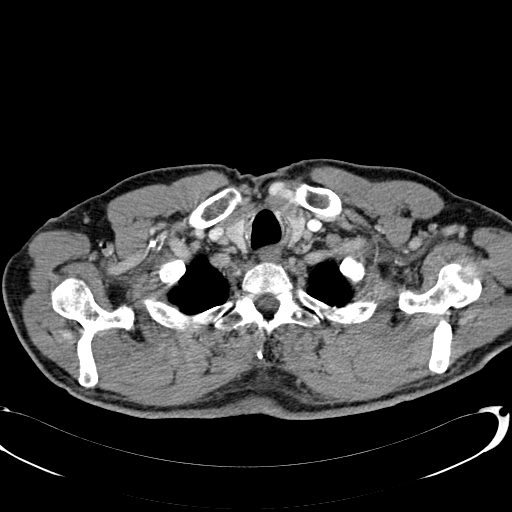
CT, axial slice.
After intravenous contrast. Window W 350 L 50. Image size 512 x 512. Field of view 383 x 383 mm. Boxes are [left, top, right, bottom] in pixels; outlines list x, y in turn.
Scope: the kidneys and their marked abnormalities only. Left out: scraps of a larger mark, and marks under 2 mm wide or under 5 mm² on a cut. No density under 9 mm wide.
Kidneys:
This slice is roughly 29 cm above the level of the kidneys and shows no kidney.